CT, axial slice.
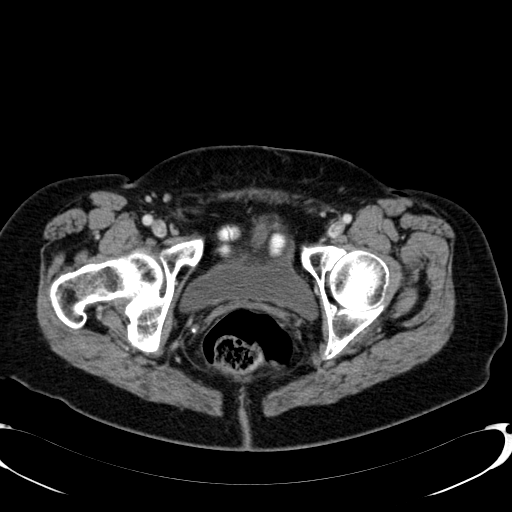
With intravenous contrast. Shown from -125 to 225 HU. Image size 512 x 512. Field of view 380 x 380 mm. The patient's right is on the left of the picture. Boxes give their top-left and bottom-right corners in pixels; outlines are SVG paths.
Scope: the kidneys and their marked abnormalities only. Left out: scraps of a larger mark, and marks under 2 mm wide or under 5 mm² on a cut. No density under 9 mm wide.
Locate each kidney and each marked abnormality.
This slice is roughly 16 cm below the level of the kidneys and shows no kidney.